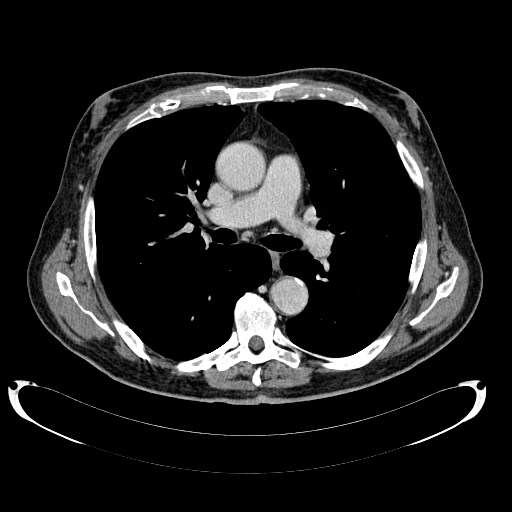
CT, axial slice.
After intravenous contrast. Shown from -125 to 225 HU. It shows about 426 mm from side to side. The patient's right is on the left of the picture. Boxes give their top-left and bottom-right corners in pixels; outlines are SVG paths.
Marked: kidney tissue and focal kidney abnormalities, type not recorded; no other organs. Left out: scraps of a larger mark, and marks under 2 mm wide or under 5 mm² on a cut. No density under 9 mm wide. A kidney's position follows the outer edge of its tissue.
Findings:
This slice is roughly 15 cm above the level of the kidneys and shows no kidney.